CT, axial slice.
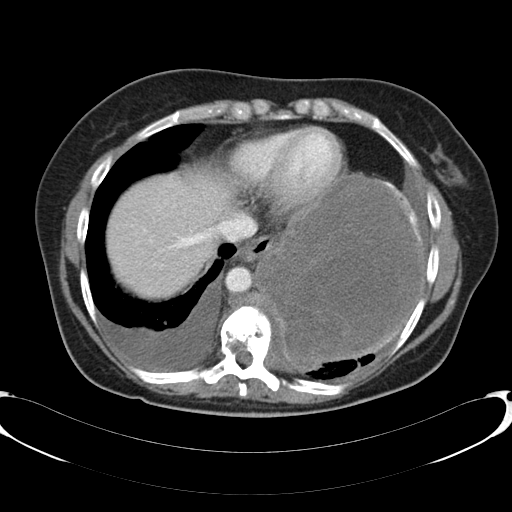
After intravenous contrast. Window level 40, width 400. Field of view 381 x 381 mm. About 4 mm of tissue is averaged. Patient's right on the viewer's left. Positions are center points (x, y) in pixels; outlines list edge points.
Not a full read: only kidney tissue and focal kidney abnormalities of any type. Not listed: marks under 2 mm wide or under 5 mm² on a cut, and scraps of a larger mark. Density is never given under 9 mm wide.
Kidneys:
This slice is roughly 4 cm above the level of the kidneys and shows no kidney.